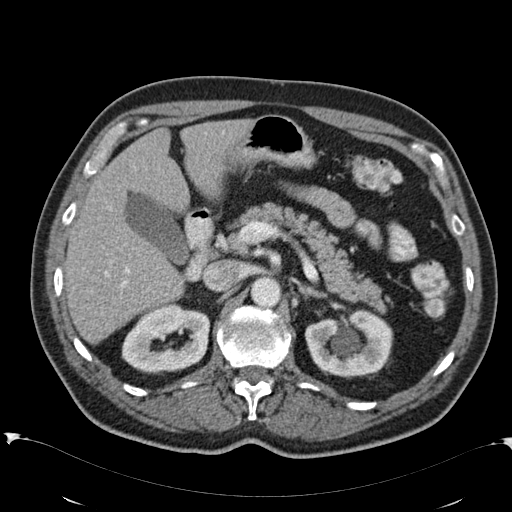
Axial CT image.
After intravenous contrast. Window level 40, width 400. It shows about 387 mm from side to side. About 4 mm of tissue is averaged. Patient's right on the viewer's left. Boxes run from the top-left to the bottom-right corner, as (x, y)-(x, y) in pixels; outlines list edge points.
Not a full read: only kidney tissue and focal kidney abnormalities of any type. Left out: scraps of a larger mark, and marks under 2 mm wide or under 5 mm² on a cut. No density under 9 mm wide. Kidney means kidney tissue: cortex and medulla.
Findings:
Right kidney tissue: outline (167, 306) (178, 307) (184, 312) (200, 312) (207, 316) (210, 322) (210, 331) (208, 345) (204, 355) (198, 363) (184, 369) (174, 371) (150, 373) (132, 367) (122, 357) (122, 344) (125, 337) (136, 322) (144, 315) (158, 308). Left kidney tissue: outline (357, 311) (369, 312) (370, 314) (377, 316) (378, 318) (385, 321) (385, 323) (392, 331) (392, 347) (390, 348) (388, 361) (376, 373) (366, 374) (364, 376) (344, 377) (325, 372) (315, 364) (314, 360) (312, 359) (310, 350) (308, 349) (307, 341) (305, 339) (305, 332) (308, 325) (315, 324) (323, 320) (336, 320) (339, 323) (337, 333) (325, 343) (325, 347) (328, 349) (330, 353) (335, 355) (338, 359) (346, 360) (349, 357) (358, 354) (366, 342) (364, 333) (349, 321) (351, 315).
No focal abnormality is marked in either kidney on this image.